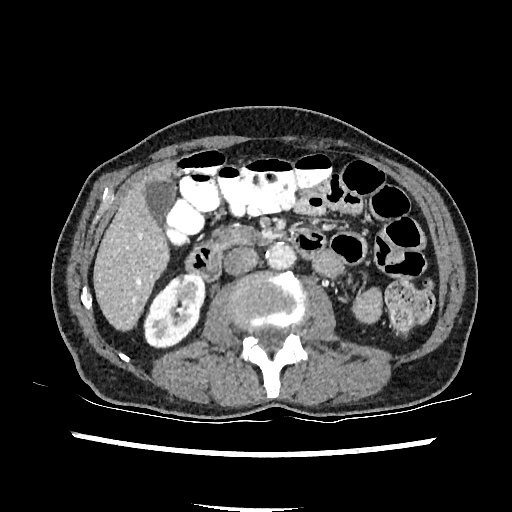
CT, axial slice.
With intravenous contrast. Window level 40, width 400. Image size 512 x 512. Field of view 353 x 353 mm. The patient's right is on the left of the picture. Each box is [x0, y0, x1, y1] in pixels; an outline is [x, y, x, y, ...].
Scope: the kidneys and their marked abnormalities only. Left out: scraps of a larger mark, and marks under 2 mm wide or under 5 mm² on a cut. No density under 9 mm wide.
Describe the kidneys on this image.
The right renal parenchyma is at [143, 272, 207, 349]. The left kidney is not seen on this cut.
The right kidney has an abnormality of 0.8 x 0.6 cm, anterior part, at [175, 273, 186, 286].